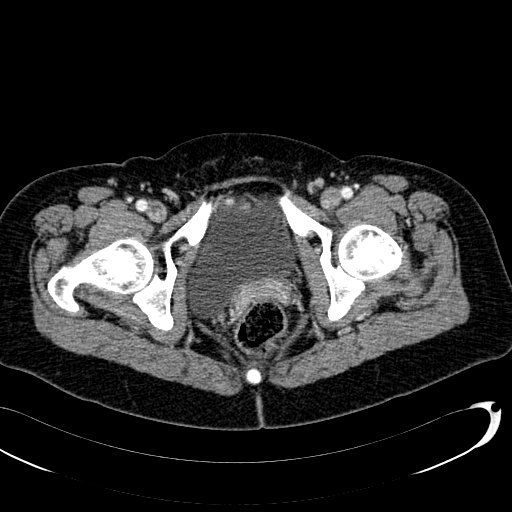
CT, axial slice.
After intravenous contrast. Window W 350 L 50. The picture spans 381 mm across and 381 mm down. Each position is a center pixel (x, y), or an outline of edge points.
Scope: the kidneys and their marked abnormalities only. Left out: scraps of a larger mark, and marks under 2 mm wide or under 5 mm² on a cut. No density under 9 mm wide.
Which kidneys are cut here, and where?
No kidney is on this slice, which lies roughly 16 cm below the level of the kidneys.
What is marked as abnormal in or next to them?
None.